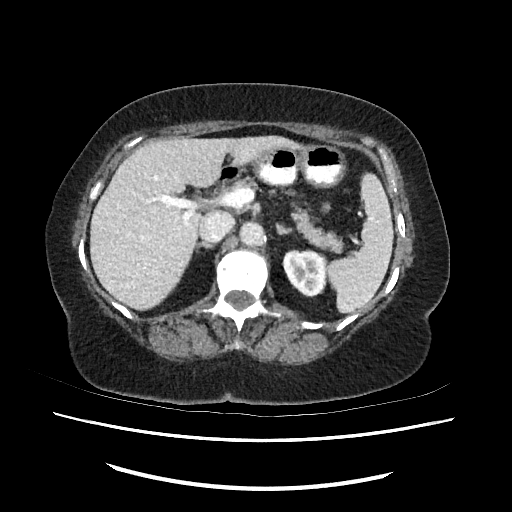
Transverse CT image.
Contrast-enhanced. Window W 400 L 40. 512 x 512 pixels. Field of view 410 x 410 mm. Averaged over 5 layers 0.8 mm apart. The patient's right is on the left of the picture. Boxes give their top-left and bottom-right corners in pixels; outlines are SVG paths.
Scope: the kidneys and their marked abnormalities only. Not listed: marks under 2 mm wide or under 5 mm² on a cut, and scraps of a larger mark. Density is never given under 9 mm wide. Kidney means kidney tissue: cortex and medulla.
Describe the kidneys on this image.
No right kidney on this image. The left renal parenchyma is at x1=281 y1=248 x2=328 y2=298; the slice crosses its upper third.
No focal abnormality is marked in the left kidney on this image.